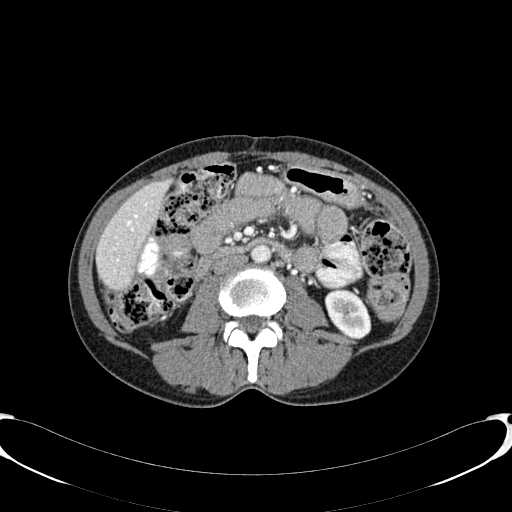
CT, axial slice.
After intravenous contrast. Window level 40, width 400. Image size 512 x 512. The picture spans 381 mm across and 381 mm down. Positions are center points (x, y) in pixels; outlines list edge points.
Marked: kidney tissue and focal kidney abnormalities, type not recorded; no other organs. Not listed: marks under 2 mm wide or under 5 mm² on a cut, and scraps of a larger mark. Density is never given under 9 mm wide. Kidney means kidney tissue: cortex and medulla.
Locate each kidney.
No right kidney on this image. Left kidney tissue: outline (336, 290) (347, 290) (348, 292) (355, 294) (363, 301) (364, 305) (366, 306) (368, 315) (370, 316) (371, 329) (370, 333) (363, 339) (352, 339) (351, 337) (341, 332) (332, 323) (331, 318) (329, 317) (327, 306) (325, 305) (325, 297) (328, 295) (328, 293) (335, 292), cut through its lower pole.
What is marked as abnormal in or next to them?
No focal lesion is recorded in the left kidney on this cut.